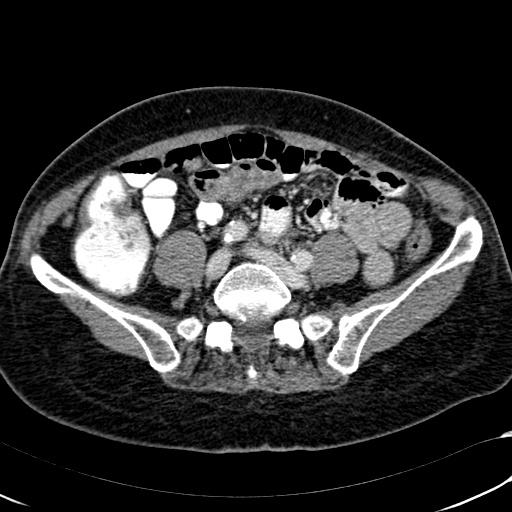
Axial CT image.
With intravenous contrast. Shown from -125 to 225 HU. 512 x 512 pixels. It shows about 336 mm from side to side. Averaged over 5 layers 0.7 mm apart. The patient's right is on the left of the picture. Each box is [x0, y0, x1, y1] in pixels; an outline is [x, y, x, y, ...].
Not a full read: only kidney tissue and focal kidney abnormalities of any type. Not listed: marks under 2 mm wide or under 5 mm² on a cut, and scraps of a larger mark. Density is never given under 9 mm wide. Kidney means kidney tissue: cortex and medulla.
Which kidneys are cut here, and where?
No kidney is on this slice, which lies about 4 cm below the level of the kidneys.
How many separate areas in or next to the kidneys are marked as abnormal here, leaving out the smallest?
None.